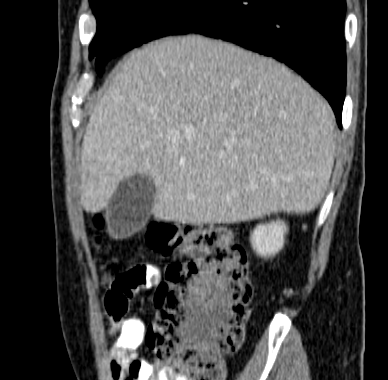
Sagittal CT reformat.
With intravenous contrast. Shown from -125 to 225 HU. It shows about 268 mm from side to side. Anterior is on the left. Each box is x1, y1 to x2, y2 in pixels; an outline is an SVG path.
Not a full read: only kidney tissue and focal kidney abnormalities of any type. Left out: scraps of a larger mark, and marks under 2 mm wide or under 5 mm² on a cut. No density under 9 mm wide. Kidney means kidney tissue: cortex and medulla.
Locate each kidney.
Right kidney tissue: x1=250 y1=221 x2=287 y2=260.
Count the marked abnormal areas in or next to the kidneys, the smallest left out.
None.
No lesion is recorded in the right kidney on this cut.